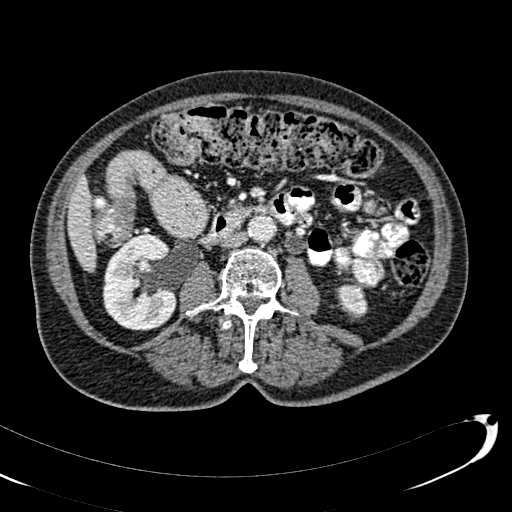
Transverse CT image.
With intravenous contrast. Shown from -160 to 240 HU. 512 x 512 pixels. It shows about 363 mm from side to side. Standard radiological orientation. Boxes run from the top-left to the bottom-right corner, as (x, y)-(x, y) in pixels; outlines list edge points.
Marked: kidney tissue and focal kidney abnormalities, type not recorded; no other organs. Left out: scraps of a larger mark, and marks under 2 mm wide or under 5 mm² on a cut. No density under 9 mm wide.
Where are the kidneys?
Right kidney (102, 232)-(178, 332), at the level of its interpolar region. Left kidney tissue: (335, 280)-(369, 321); the slice crosses its lower pole.
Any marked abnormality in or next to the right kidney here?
No. No focal lesion is recorded in the right kidney on this cut.
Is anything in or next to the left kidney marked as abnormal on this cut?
No. No focal lesion is recorded in the left kidney on this cut.